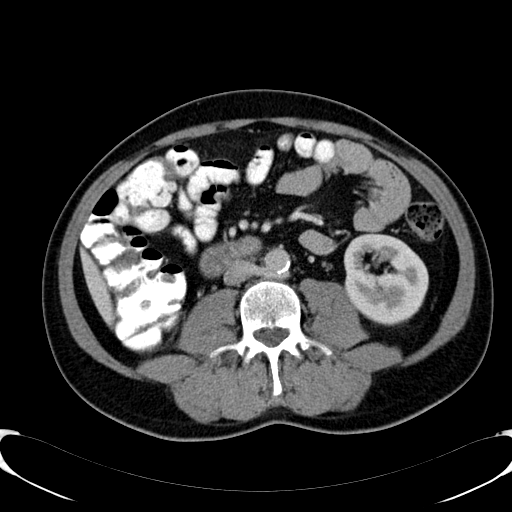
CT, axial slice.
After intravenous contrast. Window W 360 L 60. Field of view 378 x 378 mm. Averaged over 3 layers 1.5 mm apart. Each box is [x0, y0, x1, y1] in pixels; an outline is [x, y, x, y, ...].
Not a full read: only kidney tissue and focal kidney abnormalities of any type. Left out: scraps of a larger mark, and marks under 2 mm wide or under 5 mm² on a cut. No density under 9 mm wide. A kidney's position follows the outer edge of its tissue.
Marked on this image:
The right renal fossa holds no kidney. Left kidney [342, 232, 431, 326].